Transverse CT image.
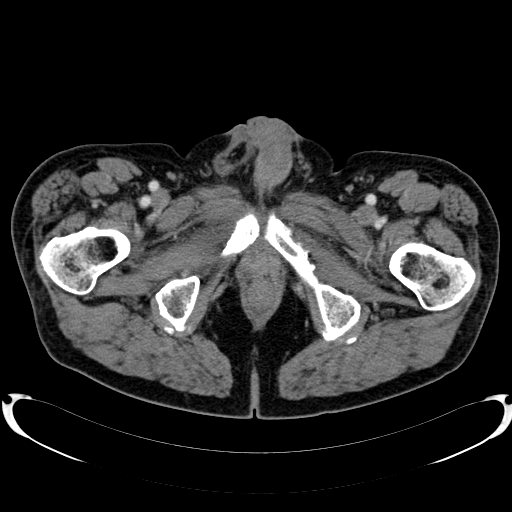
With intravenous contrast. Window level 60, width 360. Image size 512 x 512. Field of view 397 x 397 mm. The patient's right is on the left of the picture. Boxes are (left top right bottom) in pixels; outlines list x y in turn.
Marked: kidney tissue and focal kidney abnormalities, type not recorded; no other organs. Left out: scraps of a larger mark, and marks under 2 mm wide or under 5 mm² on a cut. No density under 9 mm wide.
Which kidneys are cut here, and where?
No kidney is on this slice, which lies roughly 21 cm below the level of the kidneys.
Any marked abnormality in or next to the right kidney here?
No.
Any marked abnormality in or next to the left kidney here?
No.